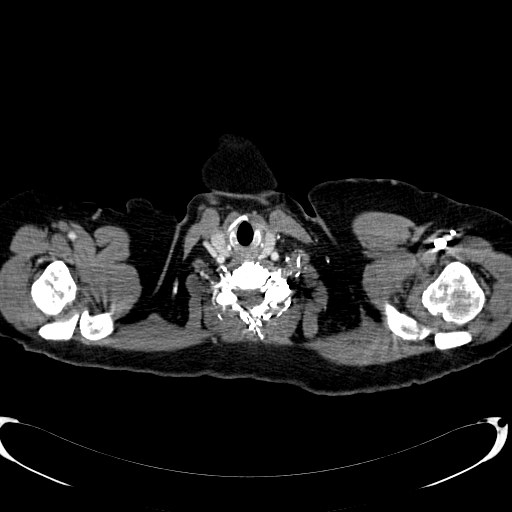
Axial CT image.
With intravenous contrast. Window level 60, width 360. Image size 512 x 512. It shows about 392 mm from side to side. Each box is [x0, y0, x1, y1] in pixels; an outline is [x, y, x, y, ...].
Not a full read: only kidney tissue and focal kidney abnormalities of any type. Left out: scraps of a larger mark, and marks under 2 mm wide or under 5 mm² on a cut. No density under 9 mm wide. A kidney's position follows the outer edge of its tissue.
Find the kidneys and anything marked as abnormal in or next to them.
This slice is about 30 cm above the level of the kidneys and shows no kidney.